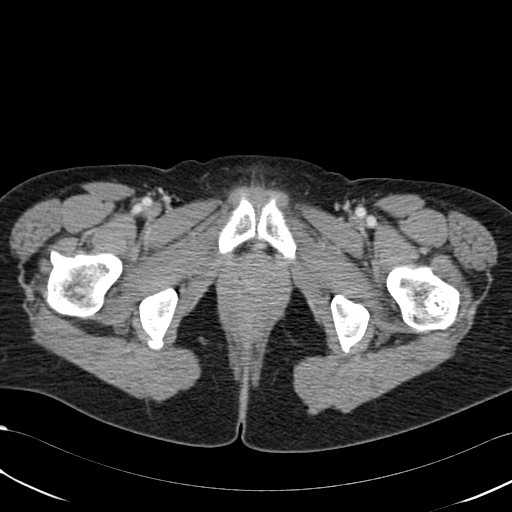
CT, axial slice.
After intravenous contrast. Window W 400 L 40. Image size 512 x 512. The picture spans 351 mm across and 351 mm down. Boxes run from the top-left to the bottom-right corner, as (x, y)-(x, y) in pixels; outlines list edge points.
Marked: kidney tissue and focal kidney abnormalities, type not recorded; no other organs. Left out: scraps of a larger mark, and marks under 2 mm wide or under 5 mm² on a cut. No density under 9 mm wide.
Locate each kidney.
No kidney is on this slice, which lies about 21 cm below the level of the kidneys.
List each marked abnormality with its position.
None.